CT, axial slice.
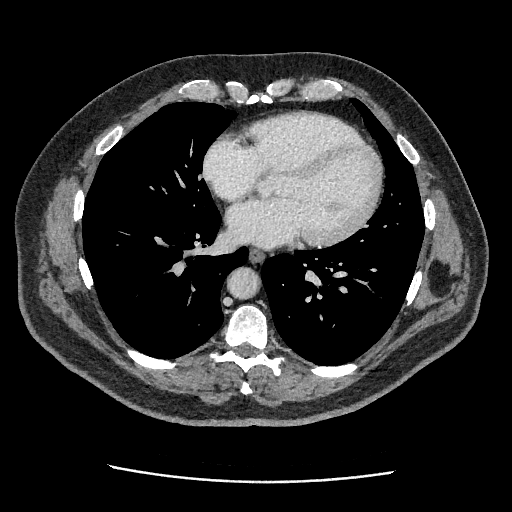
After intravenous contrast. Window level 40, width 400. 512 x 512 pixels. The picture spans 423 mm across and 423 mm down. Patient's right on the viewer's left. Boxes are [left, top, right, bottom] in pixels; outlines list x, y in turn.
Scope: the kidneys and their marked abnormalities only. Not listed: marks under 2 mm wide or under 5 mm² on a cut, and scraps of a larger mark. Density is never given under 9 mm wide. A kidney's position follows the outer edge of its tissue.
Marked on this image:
The slice lies above the level of the kidneys, by roughly 10 cm; no kidney tissue is cut.